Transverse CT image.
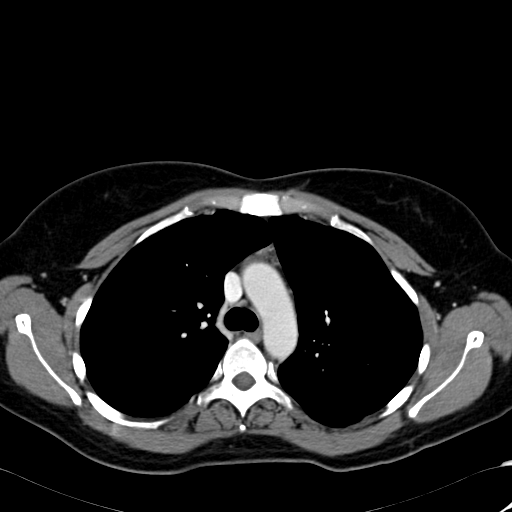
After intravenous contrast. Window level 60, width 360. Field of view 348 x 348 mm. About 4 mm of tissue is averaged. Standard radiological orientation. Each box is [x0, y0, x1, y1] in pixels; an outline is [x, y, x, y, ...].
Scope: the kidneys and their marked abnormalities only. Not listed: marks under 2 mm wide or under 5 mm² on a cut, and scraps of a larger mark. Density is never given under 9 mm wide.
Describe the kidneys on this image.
The slice lies above the level of the kidneys, by about 18 cm; no kidney tissue is cut.